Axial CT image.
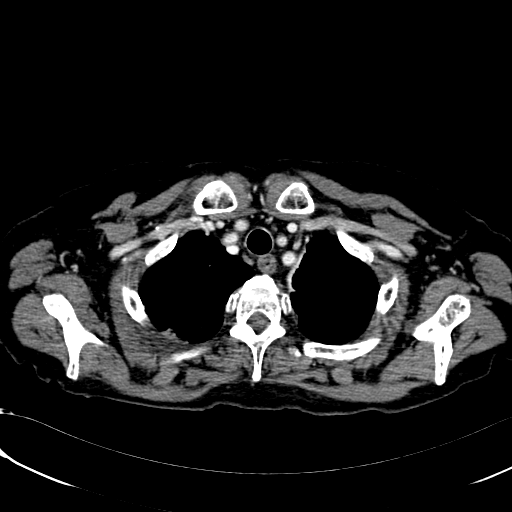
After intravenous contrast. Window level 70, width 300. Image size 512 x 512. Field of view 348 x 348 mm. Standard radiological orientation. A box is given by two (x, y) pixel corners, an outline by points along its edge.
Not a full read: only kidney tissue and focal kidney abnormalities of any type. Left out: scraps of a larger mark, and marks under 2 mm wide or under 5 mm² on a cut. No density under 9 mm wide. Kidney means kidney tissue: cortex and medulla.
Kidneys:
The slice lies above the level of the kidneys, by about 24 cm; no kidney tissue is cut.